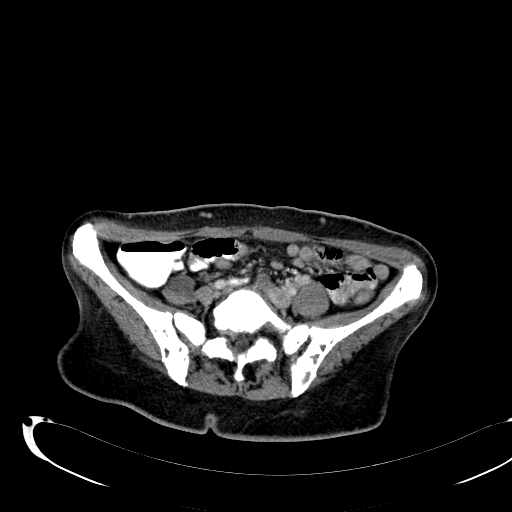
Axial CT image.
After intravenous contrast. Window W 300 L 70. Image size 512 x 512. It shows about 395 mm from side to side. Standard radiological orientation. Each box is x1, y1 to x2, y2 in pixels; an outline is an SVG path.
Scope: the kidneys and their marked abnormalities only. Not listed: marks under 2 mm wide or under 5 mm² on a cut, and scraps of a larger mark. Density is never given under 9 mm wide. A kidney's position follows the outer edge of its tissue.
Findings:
No kidney is on this slice, which lies about 3 cm below the level of the kidneys.